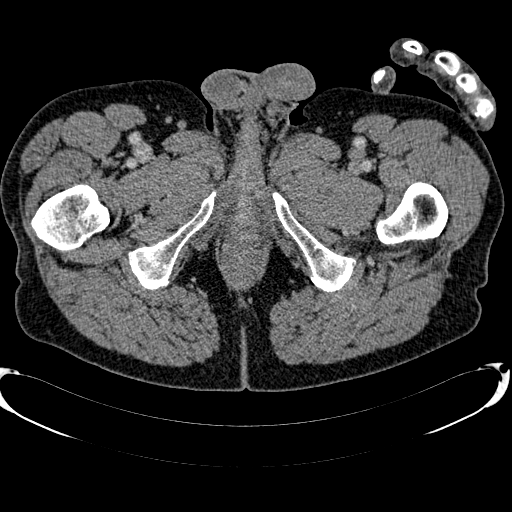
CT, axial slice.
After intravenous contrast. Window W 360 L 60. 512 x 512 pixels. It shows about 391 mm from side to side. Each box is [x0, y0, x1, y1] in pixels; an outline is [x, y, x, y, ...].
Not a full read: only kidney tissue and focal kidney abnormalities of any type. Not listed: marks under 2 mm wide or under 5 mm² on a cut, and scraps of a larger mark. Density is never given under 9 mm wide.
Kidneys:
This slice is about 23 cm below the level of the kidneys and shows no kidney.